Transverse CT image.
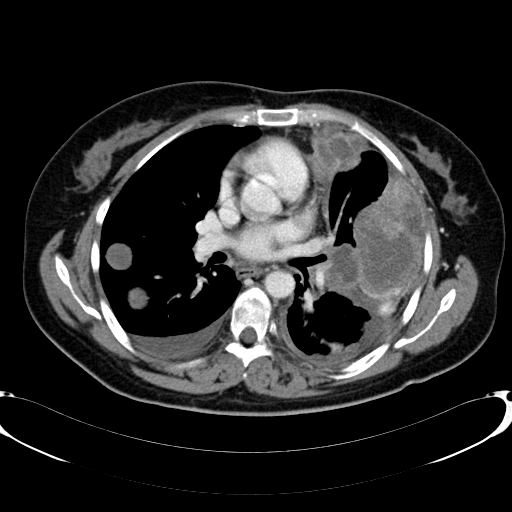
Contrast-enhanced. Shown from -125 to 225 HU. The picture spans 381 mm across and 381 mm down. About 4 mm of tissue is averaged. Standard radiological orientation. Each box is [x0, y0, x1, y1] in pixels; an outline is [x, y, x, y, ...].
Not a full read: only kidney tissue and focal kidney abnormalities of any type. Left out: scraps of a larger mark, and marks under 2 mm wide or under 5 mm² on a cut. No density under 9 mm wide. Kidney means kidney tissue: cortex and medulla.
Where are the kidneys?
The slice lies above the level of the kidneys, by about 11 cm; no kidney tissue is cut.
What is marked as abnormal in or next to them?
None.